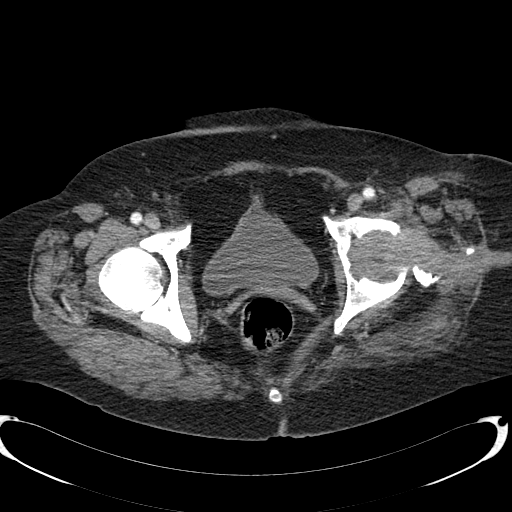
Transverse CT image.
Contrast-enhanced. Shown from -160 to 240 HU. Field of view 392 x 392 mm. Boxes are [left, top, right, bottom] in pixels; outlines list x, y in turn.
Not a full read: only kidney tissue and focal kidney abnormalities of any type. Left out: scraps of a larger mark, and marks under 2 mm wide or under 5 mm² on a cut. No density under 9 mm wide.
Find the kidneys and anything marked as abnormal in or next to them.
No kidney is on this slice, which lies about 19 cm below the level of the kidneys.